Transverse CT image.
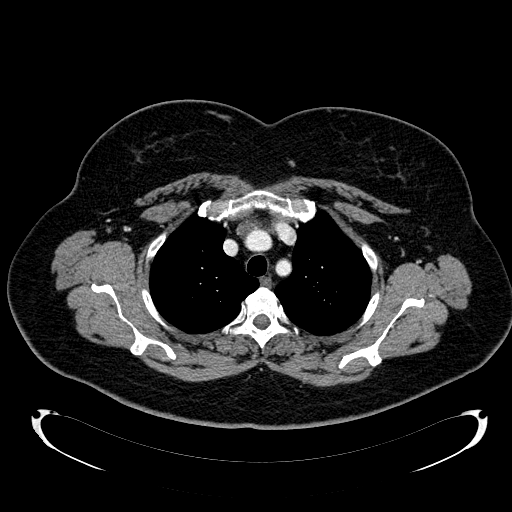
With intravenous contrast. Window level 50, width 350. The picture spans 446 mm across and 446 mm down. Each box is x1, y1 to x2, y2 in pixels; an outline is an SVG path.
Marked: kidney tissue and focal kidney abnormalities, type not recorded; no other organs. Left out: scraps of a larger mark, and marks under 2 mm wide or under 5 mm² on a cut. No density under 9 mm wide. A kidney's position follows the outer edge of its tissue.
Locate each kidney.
The slice lies above the level of the kidneys, by about 22 cm; no kidney tissue is cut.
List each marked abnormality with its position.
None.